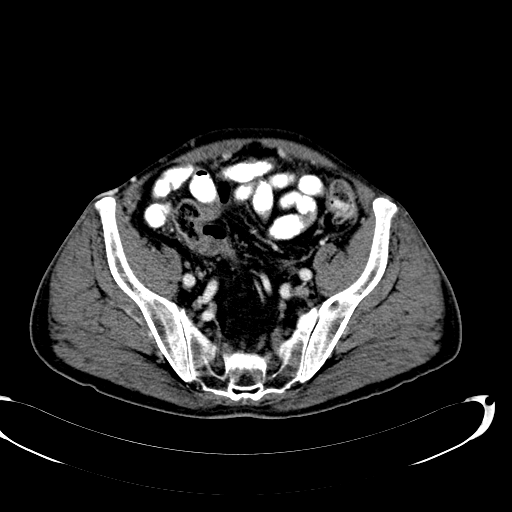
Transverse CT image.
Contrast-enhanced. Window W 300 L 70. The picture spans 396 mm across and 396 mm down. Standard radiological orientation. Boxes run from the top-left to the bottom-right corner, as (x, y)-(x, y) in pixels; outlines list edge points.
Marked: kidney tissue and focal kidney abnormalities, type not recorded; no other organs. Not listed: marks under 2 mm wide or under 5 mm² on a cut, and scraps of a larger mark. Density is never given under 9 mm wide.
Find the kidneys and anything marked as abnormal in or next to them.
This slice is about 9 cm below the level of the kidney and shows no kidney.